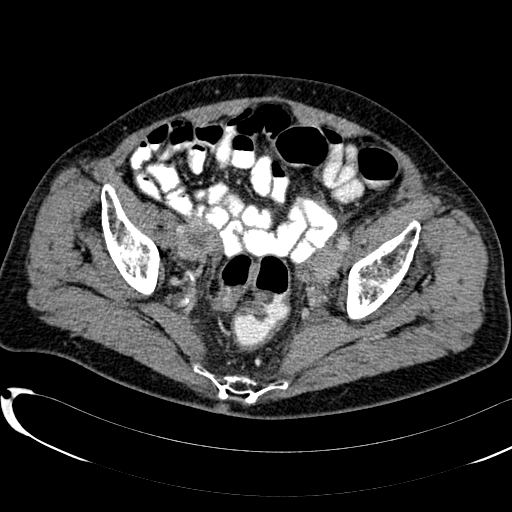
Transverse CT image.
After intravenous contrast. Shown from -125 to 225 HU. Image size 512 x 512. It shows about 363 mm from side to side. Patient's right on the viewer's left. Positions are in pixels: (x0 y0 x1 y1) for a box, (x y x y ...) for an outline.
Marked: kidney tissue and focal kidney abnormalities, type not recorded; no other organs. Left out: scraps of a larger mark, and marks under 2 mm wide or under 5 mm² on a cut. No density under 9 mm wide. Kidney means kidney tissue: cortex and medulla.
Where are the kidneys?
No kidney is on this slice, which lies about 8 cm below the level of the kidneys.
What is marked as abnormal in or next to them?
None.